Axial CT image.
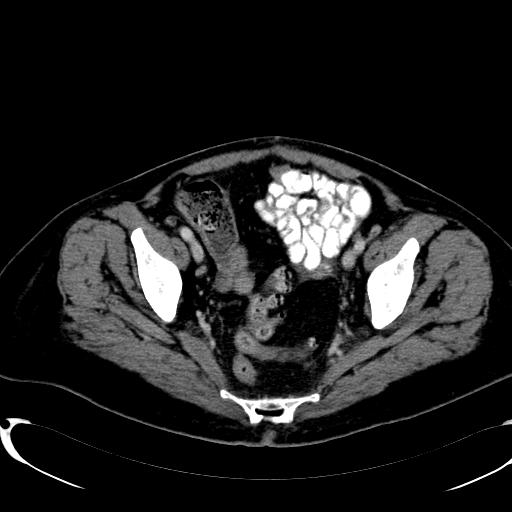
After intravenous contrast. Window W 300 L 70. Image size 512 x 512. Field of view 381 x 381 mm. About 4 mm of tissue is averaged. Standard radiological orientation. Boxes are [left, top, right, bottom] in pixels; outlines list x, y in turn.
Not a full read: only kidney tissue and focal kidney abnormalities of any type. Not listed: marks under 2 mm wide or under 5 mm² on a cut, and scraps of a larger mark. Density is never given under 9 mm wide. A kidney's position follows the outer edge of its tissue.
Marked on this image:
The slice lies below the level of the kidneys, by about 11 cm; no kidney tissue is cut.